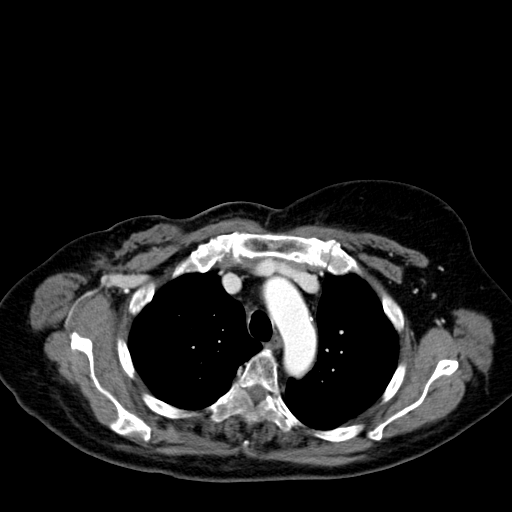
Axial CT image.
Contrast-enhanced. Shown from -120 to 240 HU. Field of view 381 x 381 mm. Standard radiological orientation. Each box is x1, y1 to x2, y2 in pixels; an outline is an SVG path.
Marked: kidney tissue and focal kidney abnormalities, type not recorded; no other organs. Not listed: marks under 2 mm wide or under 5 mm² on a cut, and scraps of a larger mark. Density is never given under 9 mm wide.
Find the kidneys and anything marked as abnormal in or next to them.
The slice lies above the level of the kidneys, by roughly 16 cm; no kidney tissue is cut.